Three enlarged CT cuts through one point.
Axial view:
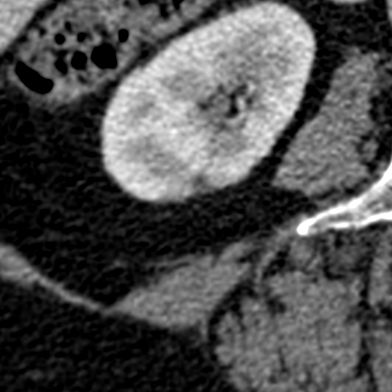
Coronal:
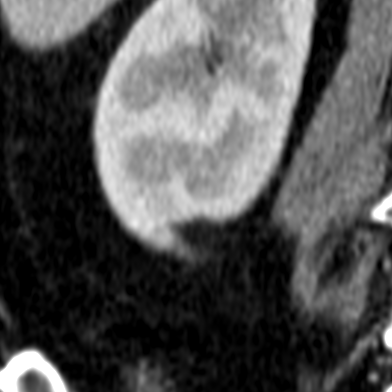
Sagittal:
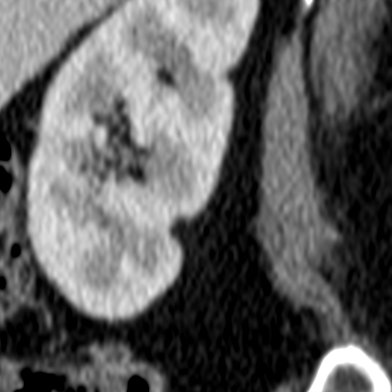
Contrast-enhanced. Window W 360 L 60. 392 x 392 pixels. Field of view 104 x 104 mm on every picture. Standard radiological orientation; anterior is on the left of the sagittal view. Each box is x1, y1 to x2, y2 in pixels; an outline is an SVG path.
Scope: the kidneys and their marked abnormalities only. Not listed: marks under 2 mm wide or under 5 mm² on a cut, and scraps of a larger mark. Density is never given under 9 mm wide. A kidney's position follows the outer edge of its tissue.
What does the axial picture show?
Right kidney x1=98 y1=0 x2=318 y2=202.
0.7 x 0.6 cm focal lesion of the right kidney, posterior part, at x1=188 y1=172 x2=216 y2=197.
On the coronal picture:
The right renal parenchyma is at x1=93 y1=0 x2=319 y2=248 (partly outside the picture).
Focal lesion of the right kidney, medial part, at x1=189 y1=214 x2=226 y2=229.
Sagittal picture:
Right kidney tissue: x1=24 y1=0 x2=262 y2=326.
Right renal focal lesion, posterior part, at x1=173 y1=214 x2=197 y2=228.
The focal lesion at x1=188 y1=172 x2=216 y2=197 (axial), x1=189 y1=214 x2=226 y2=229 (coronal) and x1=173 y1=214 x2=197 y2=228 (sagittal) is one and the same: right kidney, posterior part, at the junction of the lower pole and mid portion, 0.7 x 0.6 cm on the axial cut.